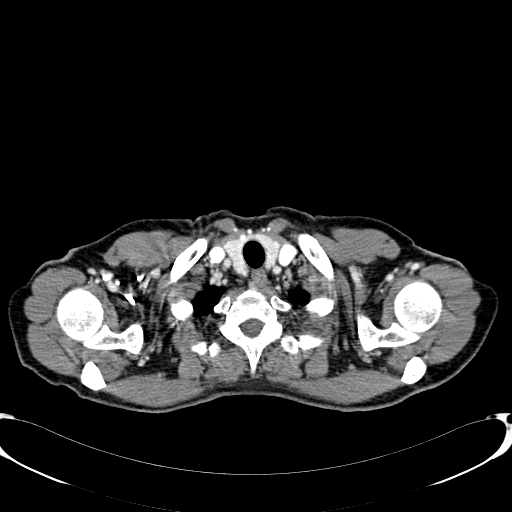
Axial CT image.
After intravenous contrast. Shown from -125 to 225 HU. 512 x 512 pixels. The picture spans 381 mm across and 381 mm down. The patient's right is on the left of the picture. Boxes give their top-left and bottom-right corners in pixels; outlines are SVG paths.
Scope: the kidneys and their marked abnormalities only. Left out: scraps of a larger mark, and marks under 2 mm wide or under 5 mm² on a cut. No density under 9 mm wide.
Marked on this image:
No kidney is on this slice, which lies roughly 27 cm above the level of the kidneys.